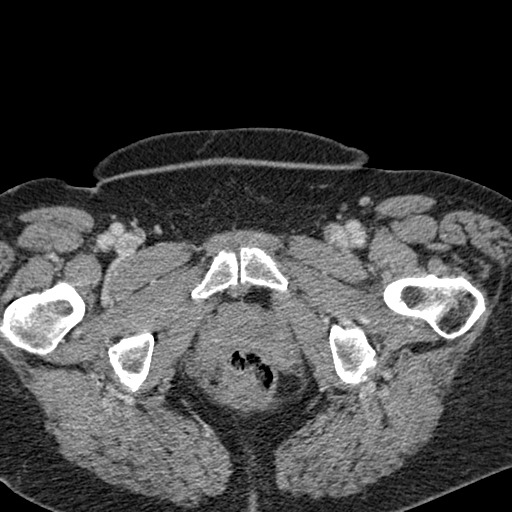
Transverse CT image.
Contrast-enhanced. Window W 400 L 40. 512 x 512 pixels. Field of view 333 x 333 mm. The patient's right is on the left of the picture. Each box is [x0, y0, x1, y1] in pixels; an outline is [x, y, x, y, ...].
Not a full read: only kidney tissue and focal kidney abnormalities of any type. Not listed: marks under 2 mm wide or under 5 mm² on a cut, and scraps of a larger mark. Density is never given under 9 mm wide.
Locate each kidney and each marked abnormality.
No kidney is on this slice, which lies roughly 19 cm below the level of the kidneys.